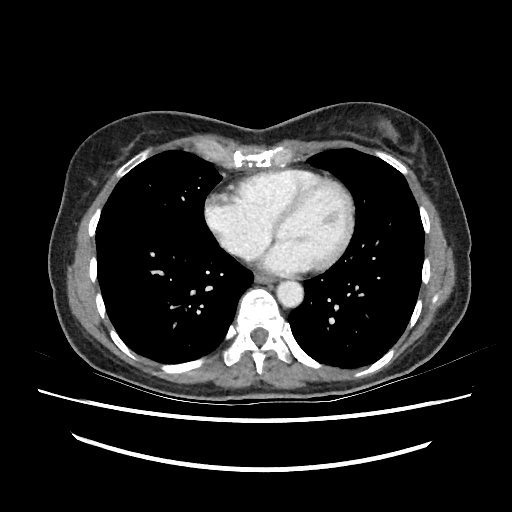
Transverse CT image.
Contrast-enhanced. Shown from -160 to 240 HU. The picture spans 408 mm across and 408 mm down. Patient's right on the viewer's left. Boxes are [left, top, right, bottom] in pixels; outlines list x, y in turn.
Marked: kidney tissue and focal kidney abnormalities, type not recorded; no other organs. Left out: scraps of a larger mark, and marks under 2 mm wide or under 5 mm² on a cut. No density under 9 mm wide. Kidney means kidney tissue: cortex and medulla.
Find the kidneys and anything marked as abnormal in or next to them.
No kidney is on this slice, which lies about 8 cm above the level of the kidneys.